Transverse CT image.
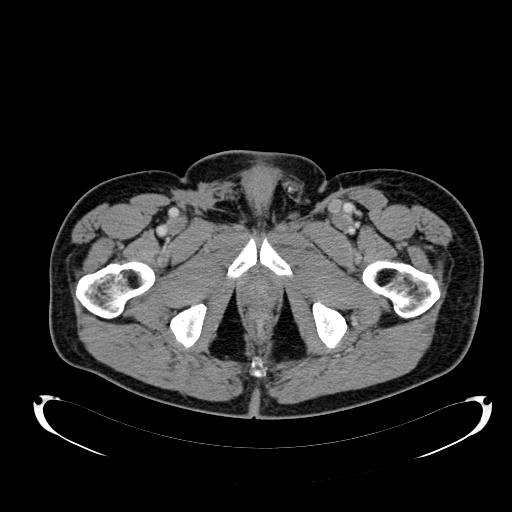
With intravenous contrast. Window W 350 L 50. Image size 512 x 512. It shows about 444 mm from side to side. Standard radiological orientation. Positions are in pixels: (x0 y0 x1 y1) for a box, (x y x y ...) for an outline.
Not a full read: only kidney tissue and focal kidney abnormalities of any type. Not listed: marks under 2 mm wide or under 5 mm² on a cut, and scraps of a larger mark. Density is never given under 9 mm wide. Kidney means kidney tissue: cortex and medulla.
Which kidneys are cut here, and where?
This slice is about 21 cm below the level of the kidneys and shows no kidney.
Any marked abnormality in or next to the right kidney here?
No.
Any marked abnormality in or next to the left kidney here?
No.